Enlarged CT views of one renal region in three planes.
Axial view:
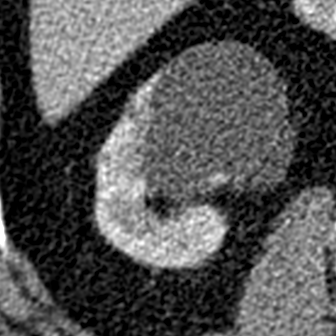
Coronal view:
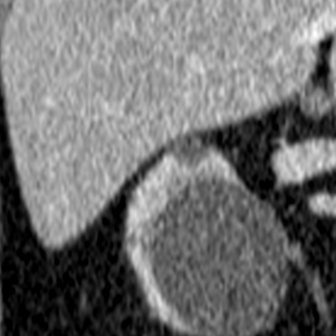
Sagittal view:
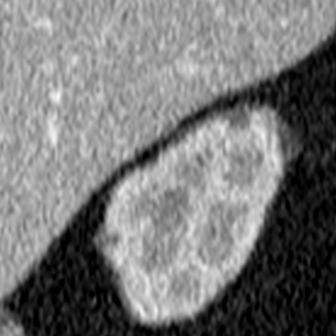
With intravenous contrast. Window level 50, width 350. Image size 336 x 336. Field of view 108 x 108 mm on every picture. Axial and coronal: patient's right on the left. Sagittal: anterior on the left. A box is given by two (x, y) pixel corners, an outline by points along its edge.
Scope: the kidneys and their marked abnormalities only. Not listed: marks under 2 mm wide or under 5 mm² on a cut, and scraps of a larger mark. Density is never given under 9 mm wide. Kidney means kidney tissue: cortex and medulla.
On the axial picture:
Right kidney tissue: outline (144, 113) (149, 114) (149, 122) (144, 133) (144, 149) (139, 166) (142, 170) (142, 178) (150, 186) (159, 191) (159, 195) (146, 196) (142, 200) (142, 202) (145, 203) (153, 213) (165, 218) (180, 216) (186, 211) (219, 211) (225, 216) (225, 224) (227, 226) (224, 237) (220, 239) (217, 245) (217, 249) (212, 252) (202, 264) (196, 264) (192, 269) (155, 269) (154, 266) (148, 262) (143, 262) (135, 257) (131, 257) (128, 252) (121, 250) (116, 247) (114, 243) (110, 242) (101, 230) (96, 230) (96, 222) (93, 217) (93, 195) (98, 187) (98, 153) (103, 150) (110, 131) (123, 114) (131, 116) (135, 121) (139, 121) (142, 119).
| Finding and side | Description | Size on this cut | Attenuation | Position |
|---|---|---|---|---|
| lesion, right kidney | anterior part | 7 mm | - | (123, 99)-(146, 123) |
| lesion, right kidney | anteromedial part | 56 mm | attenuation near 10 HU, close to water in density | outline (223, 40) (228, 40) (232, 43) (250, 45) (256, 48) (271, 63) (276, 75) (280, 77) (288, 87) (288, 95) (286, 97) (286, 122) (268, 157) (258, 167) (249, 169) (241, 174) (219, 174) (213, 180) (210, 190) (203, 198) (197, 201) (177, 201) (149, 186) (142, 179) (142, 171) (139, 167) (144, 148) (144, 132) (149, 121) (149, 102) (152, 97) (154, 80) (164, 70) (166, 65) (180, 57) (184, 50) (197, 48) (201, 45) (220, 43) |
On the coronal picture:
Right kidney tissue: outline (213, 151) (218, 152) (221, 155) (221, 160) (240, 176) (242, 184) (238, 185) (229, 177) (224, 176) (195, 177) (188, 182) (173, 199) (166, 203) (149, 235) (149, 251) (152, 258) (151, 277) (164, 292) (177, 316) (183, 323) (185, 329) (180, 330) (164, 322) (155, 320) (140, 290) (130, 255) (130, 247) (138, 245) (142, 239) (135, 233) (127, 231) (128, 206) (134, 191) (161, 158) (172, 156) (181, 167) (190, 168) (204, 162).
| Finding and side | Description | Size on this cut | Attenuation | Position |
|---|---|---|---|---|
| lesion, right kidney | - | 6 mm | - | (121, 230)-(145, 248) |
| lesion, right kidney | cut off by the picture's edge | - | - | outline (196, 176) (230, 177) (256, 196) (275, 215) (285, 233) (289, 259) (287, 290) (271, 329) (262, 335) (190, 335) (179, 321) (165, 295) (150, 277) (151, 257) (149, 254) (149, 233) (165, 203) (177, 194) (186, 182) |
| lesion, right kidney | - | 13 mm | - | (169, 131)-(212, 170) |
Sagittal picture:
Right kidney tissue: outline (253, 113) (273, 117) (283, 124) (285, 128) (279, 136) (279, 140) (282, 150) (288, 155) (276, 192) (262, 216) (256, 239) (227, 284) (216, 293) (209, 302) (180, 318) (159, 321) (140, 319) (108, 254) (108, 248) (116, 246) (119, 243) (118, 235) (115, 232) (103, 232) (106, 206) (113, 192) (129, 173) (138, 170) (149, 162) (157, 161) (165, 148) (183, 138) (197, 126) (216, 117) (222, 117) (228, 122) (228, 126) (232, 130) (240, 133) (247, 127).
| Finding and side | Description | Size on this cut | Attenuation | Position |
|---|---|---|---|---|
| lesion, right kidney | anterior part | 7 mm | - | (98, 230)-(121, 249) |
| lesion, right kidney | - | 9 mm | - | (222, 104)-(253, 135) |
| lesion, right kidney | seen only at its margin on this cut | - | - | (278, 132)-(301, 155) |
Axial (123, 99)-(146, 123), coronal (121, 230)-(145, 248) and sagittal (98, 230)-(121, 249) show the same lesion: right kidney, anterior lower pole, transverse 6 mm, AP 6 mm, craniocaudal 5 mm.